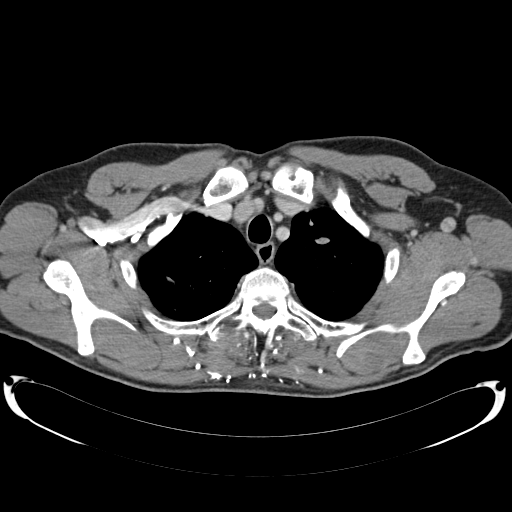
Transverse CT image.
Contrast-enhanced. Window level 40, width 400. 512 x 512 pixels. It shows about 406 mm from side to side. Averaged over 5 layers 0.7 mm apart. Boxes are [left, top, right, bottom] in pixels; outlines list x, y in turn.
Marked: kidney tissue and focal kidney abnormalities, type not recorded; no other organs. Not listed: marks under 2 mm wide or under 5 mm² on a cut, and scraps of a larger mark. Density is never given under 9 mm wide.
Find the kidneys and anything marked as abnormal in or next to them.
This slice is roughly 26 cm above the level of the kidneys and shows no kidney.